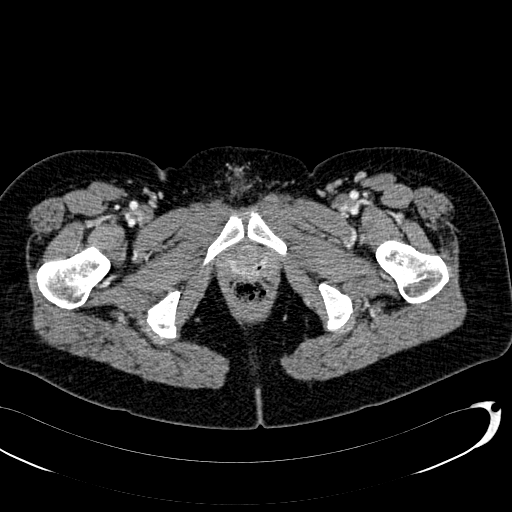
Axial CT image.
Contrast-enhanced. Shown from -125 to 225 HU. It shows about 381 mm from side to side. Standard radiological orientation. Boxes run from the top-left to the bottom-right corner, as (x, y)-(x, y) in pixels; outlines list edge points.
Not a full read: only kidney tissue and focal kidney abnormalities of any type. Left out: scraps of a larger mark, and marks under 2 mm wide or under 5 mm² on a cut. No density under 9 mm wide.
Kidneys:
This slice is about 18 cm below the level of the kidneys and shows no kidney.